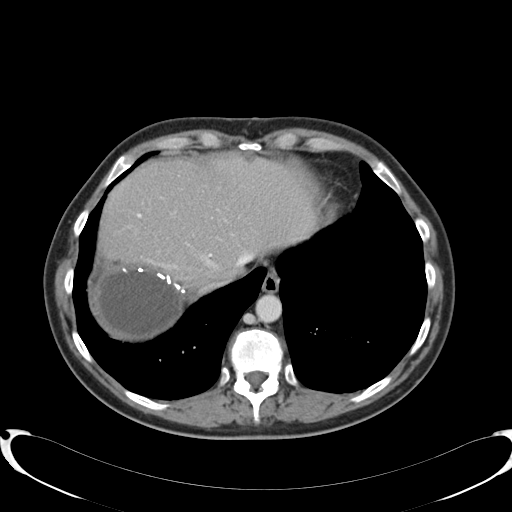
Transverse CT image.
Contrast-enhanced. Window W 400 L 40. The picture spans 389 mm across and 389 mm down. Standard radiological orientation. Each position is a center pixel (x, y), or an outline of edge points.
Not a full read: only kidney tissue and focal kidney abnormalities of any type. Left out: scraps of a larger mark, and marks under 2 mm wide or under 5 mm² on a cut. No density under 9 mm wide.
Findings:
The slice lies above the level of the kidneys, by about 4 cm; no kidney tissue is cut.